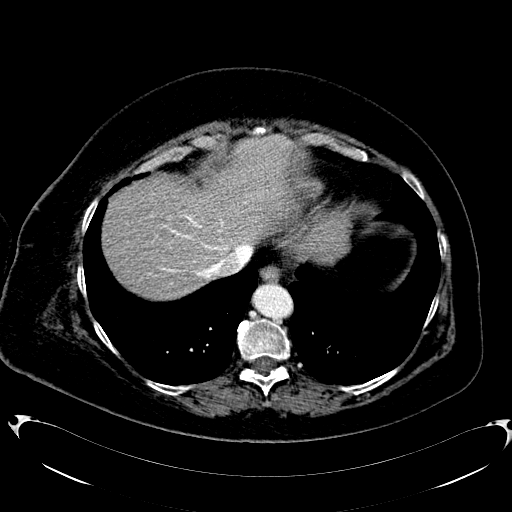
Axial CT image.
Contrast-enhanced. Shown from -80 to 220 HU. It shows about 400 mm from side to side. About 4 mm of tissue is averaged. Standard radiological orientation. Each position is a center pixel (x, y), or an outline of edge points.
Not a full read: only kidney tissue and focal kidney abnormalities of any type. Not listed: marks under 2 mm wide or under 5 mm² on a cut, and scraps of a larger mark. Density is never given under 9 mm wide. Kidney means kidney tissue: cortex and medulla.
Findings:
This slice is roughly 6 cm above the level of the kidneys and shows no kidney.